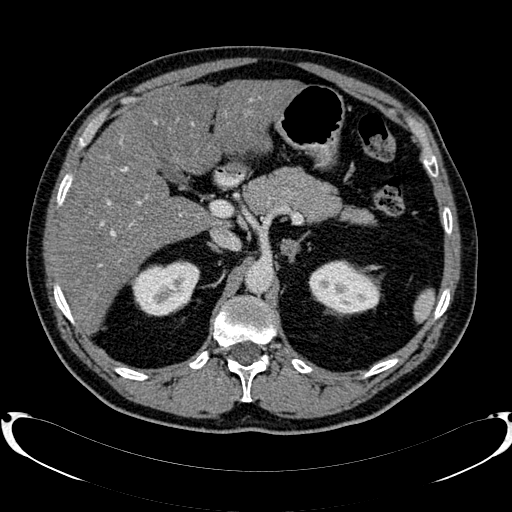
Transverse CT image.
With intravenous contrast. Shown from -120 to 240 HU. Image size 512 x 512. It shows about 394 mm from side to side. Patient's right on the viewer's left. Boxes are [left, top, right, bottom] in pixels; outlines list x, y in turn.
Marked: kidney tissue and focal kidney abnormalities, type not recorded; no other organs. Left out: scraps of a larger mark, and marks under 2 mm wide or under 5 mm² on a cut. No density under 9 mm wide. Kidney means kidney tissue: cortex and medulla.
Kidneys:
Right kidney [131, 259, 202, 318], at the level of its upper third. Left kidney tissue: [307, 260, 381, 316], at the level of its upper third.
No focal abnormality is marked in either kidney on this image.